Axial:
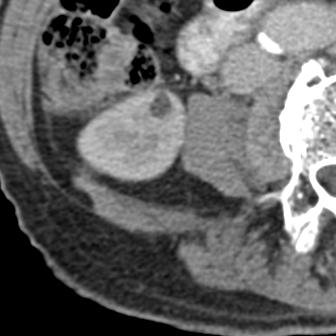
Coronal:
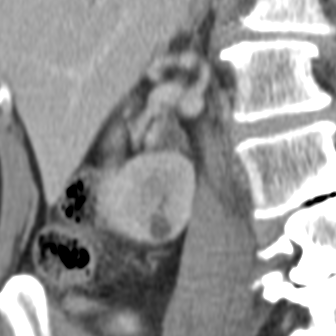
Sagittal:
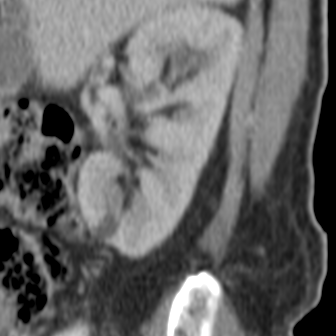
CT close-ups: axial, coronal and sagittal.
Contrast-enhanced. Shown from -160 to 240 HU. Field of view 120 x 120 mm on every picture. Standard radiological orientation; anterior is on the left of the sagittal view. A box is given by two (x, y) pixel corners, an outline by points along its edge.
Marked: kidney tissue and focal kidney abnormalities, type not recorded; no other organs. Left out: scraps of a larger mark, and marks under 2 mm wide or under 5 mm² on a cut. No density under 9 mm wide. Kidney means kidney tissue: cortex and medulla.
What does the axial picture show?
Right kidney tissue: outline (151, 91) (162, 92) (149, 106) (149, 110) (155, 118) (163, 118) (171, 110) (171, 102) (167, 98) (167, 92) (173, 93) (180, 100) (180, 104) (186, 112) (184, 146) (171, 170) (152, 180) (129, 180) (124, 182) (114, 176) (110, 176) (90, 167) (88, 162) (76, 150) (76, 135) (80, 129) (89, 120) (107, 108), at the level of its lower pole.
Focal lesion of the right kidney, anteromedial part, 10 x 8 mm, at (147, 91)-(173, 120).
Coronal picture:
Right kidney tissue: outline (141, 151) (179, 151) (191, 162) (193, 166) (194, 188) (192, 192) (190, 213) (184, 226) (175, 238) (171, 237) (170, 224) (160, 211) (152, 219) (150, 224) (151, 234) (155, 242) (145, 243) (129, 239) (109, 226) (97, 206) (97, 193) (101, 186) (101, 178) (107, 162) (109, 160) (118, 159) (126, 161).
Focal lesion of the right kidney, lower pole, 11 x 8 mm, at (147, 206)-(174, 241).
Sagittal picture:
Right kidney tissue: outline (186, 5) (201, 5) (216, 8) (242, 23) (243, 42) (238, 67) (235, 72) (233, 87) (228, 97) (226, 113) (214, 140) (213, 146) (199, 175) (188, 208) (182, 216) (177, 228) (168, 238) (159, 246) (152, 249) (144, 257) (132, 258) (108, 242) (113, 237) (119, 225) (113, 213) (109, 209) (107, 211) (99, 226) (94, 230) (91, 229) (81, 210) (78, 194) (78, 180) (81, 168) (91, 152) (111, 151) (120, 162) (120, 178) (117, 182) (122, 190) (123, 203) (127, 208) (130, 204) (132, 195) (137, 189) (141, 178) (150, 164) (150, 161) (158, 151) (145, 138) (145, 134) (155, 119) (163, 117) (166, 113) (174, 112) (187, 103) (182, 100) (182, 84) (185, 77) (193, 74) (195, 71) (190, 68) (173, 67) (171, 62) (167, 60) (162, 68) (161, 84) (149, 88) (132, 88) (130, 84) (131, 70) (128, 66) (128, 47) (137, 29) (150, 18) (160, 13).
12 x 7 mm focal lesion of the right kidney, anterior lower pole, at (90, 206)-(121, 241).
The focal lesion at (147, 91)-(173, 120) (axial), (147, 206)-(174, 241) (coronal) and (90, 206)-(121, 241) (sagittal) is one and the same: right kidney, anteromedial lower pole, transverse 8 mm, AP 10 mm, craniocaudal 11 mm.